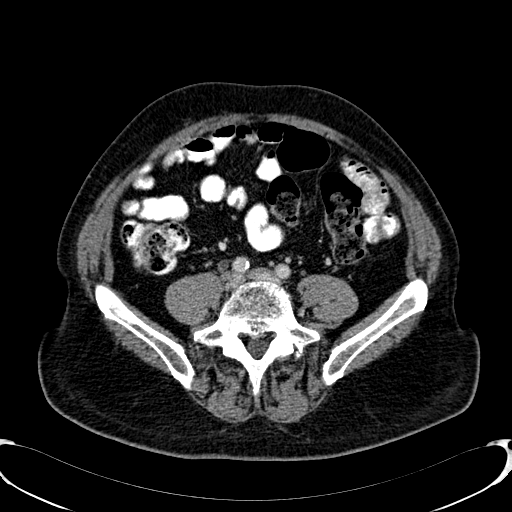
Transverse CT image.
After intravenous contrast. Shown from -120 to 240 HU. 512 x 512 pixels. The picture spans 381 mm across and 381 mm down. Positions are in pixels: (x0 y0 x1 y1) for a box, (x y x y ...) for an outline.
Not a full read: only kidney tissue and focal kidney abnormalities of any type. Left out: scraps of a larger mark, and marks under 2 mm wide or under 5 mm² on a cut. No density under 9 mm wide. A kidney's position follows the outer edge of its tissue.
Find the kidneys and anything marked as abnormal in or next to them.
No kidney is on this slice, which lies roughly 5 cm below the level of the kidneys.